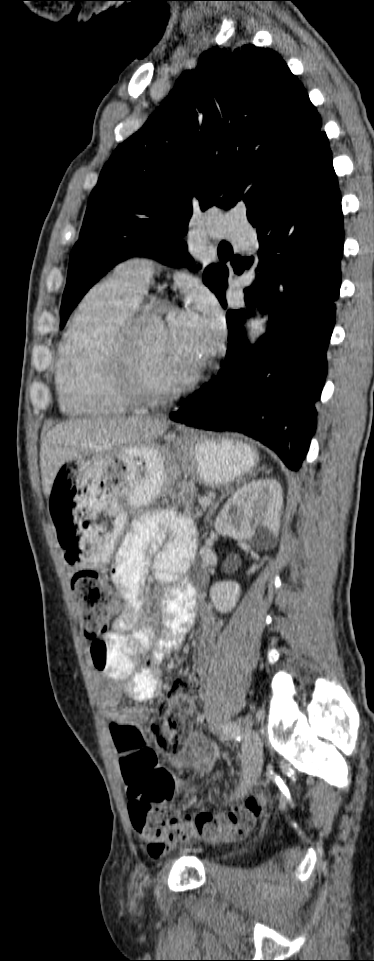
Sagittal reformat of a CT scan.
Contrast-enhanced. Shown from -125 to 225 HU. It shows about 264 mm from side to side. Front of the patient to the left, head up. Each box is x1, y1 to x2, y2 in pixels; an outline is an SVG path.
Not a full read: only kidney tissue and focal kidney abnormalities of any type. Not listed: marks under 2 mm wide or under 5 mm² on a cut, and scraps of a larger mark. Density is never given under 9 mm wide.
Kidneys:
Left kidney tissue: in two parts, outline M227 579H233L235 581H238L241 584L242 590L237 605L227 613H219L215 609L211 600V586L216 581H225Z and outline M268 477H272L277 480L282 486L283 490L284 503L281 514L279 537H274L267 529L259 525L258 526L255 535L251 541H238L236 539H229L223 535L218 534L215 518L224 506L227 499L247 482H252L257 479H266Z.
20 by 18 mm focal abnormality of the left kidney, posterior part, outline M258 525L267 528L271 533L276 537H278V543L275 547L258 551L250 545V541L254 535L255 530Z; about 5 HU inside, near water density.